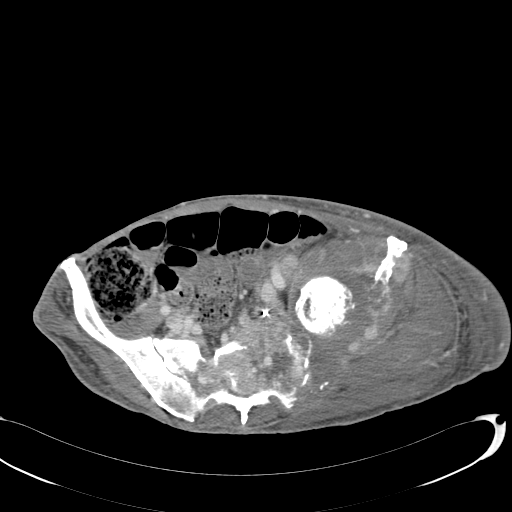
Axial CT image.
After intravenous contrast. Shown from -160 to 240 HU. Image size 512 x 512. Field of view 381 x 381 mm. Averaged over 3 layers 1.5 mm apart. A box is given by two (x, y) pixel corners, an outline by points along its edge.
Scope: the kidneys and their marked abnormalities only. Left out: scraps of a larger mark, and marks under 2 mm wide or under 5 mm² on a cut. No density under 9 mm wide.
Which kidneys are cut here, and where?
This slice is roughly 5 cm below the level of the kidney and shows no kidney.
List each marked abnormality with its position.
None.